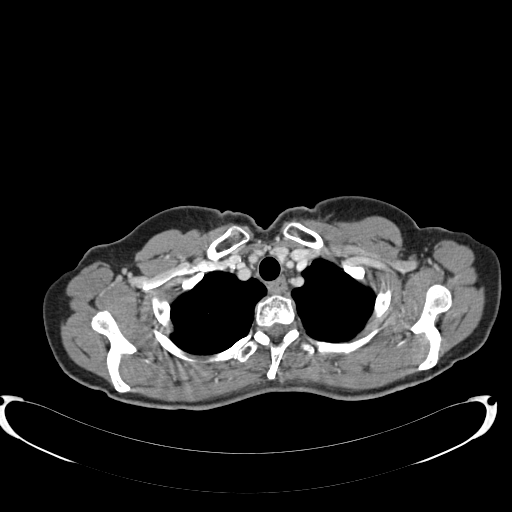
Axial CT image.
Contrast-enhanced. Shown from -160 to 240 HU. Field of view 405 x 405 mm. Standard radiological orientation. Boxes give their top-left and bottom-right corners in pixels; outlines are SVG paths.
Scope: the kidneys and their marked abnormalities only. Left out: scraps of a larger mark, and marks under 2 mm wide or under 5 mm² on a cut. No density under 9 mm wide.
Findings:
This slice is roughly 24 cm above the level of the kidney and shows no kidney.